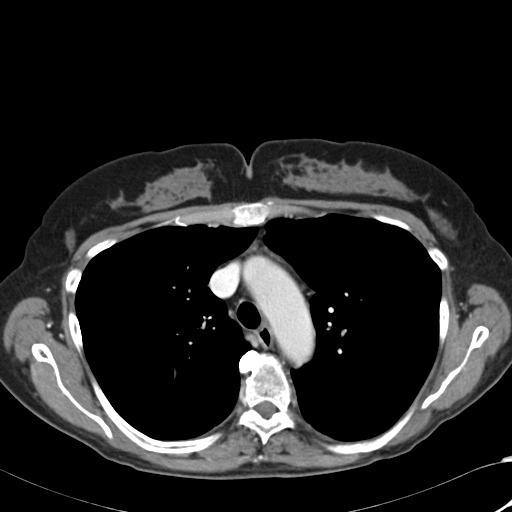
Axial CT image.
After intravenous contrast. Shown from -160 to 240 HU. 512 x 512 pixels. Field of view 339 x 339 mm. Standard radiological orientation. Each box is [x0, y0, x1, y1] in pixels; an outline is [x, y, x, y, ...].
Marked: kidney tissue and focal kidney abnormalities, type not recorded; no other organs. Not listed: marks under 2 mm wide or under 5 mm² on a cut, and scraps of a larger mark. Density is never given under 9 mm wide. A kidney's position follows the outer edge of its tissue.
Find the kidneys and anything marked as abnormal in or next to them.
The slice lies above the level of the kidney, by about 18 cm; no kidney tissue is cut.